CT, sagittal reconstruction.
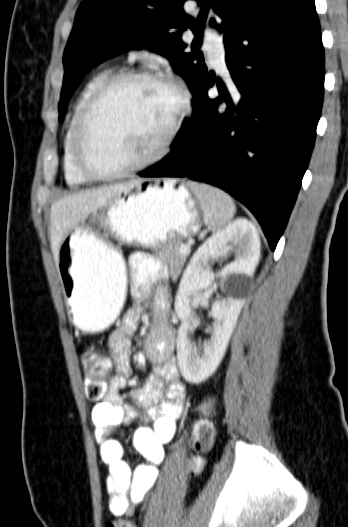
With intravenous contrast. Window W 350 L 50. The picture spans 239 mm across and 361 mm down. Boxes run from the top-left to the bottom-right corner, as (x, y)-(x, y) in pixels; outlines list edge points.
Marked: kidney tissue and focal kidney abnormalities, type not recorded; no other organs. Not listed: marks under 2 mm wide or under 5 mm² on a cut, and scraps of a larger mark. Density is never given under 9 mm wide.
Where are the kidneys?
Left kidney tissue: outline (240, 217) (248, 221) (252, 221) (254, 223) (258, 231) (261, 243) (260, 258) (253, 276) (233, 274) (225, 280) (223, 286) (217, 280) (214, 284) (197, 292) (193, 296) (191, 301) (193, 306) (193, 317) (190, 323) (192, 326) (196, 327) (194, 332) (194, 338) (198, 342) (201, 342) (208, 338) (209, 329) (212, 324) (212, 309) (215, 303) (225, 293) (235, 300) (243, 300) (243, 306) (235, 323) (226, 352) (217, 369) (204, 382) (197, 384) (188, 383) (183, 378) (177, 365) (177, 334) (178, 327) (181, 321) (175, 310) (175, 301) (179, 286) (184, 271) (198, 248) (206, 239) (213, 234) (223, 230) (234, 219).
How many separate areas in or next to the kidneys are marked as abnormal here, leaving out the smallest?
One.
The left kidney has a focal lesion of 2.1 x 1.9 cm, posterior part, at (222, 273)-(254, 301); mean about 10 HU, close to water in density, hypodense to the adjacent parenchyma (150 HU).